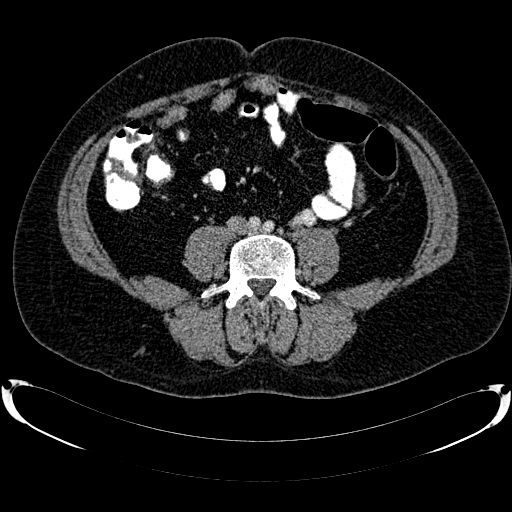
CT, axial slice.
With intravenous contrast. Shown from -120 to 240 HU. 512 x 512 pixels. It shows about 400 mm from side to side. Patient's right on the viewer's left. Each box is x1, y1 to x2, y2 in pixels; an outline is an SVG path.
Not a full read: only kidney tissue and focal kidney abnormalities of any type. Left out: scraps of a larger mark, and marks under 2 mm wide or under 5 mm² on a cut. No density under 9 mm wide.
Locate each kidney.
The slice lies below the level of the kidneys, by roughly 3 cm; no kidney tissue is cut.
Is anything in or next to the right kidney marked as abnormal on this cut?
No.
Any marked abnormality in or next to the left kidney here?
No.